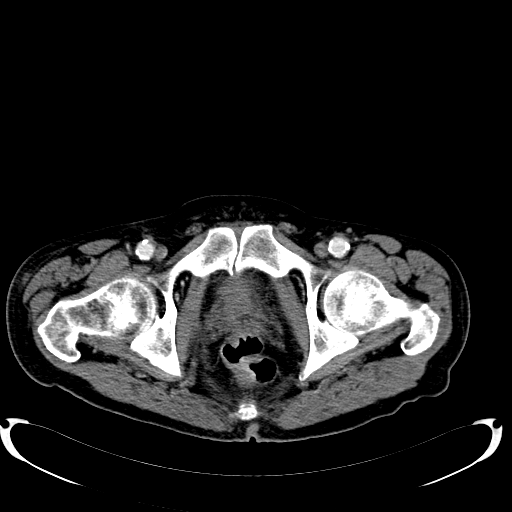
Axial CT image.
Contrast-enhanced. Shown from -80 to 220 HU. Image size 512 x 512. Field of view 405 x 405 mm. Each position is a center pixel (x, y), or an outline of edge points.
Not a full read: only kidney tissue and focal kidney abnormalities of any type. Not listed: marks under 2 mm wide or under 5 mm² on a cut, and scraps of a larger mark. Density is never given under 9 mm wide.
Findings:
The slice lies below the level of the kidney, by roughly 17 cm; no kidney tissue is cut.